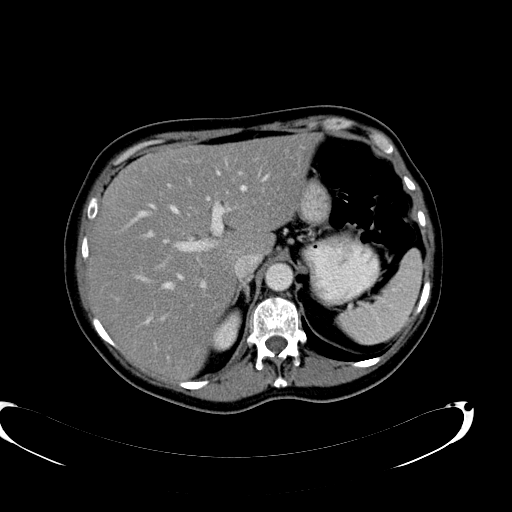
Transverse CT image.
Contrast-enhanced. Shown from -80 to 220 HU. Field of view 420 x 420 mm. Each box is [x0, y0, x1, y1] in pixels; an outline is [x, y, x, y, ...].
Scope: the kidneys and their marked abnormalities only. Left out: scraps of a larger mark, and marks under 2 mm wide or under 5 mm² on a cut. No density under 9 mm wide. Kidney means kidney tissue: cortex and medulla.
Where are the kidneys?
Right kidney tissue: [212, 310, 241, 352], cut through its upper third. The left kidney is not seen on this cut.
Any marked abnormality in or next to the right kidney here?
No. The right kidney shows no marked focal lesion here.
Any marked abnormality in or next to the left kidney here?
No.